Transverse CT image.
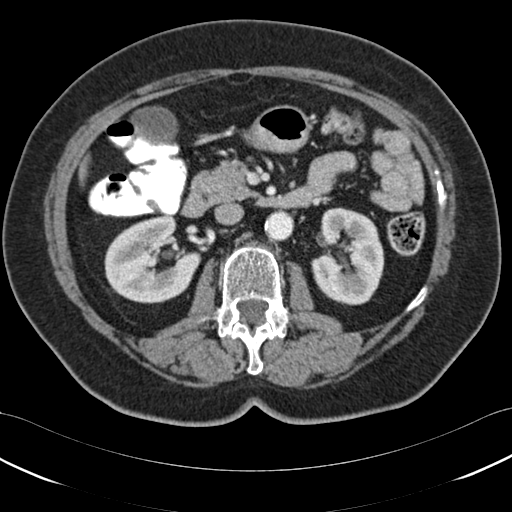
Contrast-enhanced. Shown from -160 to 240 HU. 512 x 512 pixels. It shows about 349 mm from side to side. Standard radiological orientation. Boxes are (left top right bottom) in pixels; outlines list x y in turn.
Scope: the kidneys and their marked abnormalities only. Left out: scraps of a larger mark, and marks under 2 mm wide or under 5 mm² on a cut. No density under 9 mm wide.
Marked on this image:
The right renal parenchyma is at (104 215 202 305); the slice crosses its middle third. The left renal parenchyma is at (310 206 386 306).
The right kidney shows no marked focal lesion here.